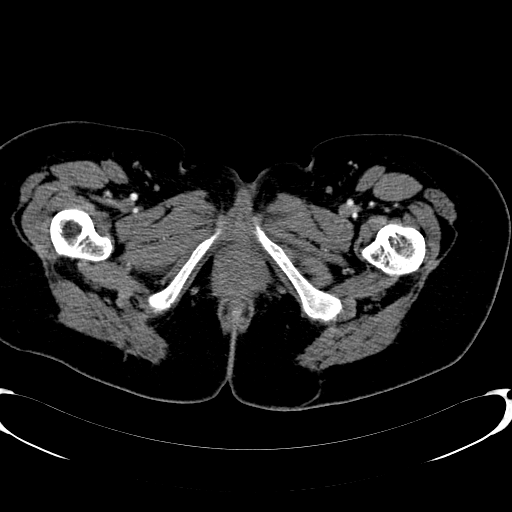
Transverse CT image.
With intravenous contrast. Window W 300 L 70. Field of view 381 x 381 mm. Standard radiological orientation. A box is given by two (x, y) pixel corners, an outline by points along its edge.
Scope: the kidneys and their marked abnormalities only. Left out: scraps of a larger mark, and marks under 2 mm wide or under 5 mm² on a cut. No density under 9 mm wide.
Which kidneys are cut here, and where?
No kidney is on this slice, which lies about 21 cm below the level of the kidneys.
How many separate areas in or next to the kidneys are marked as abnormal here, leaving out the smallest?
None.